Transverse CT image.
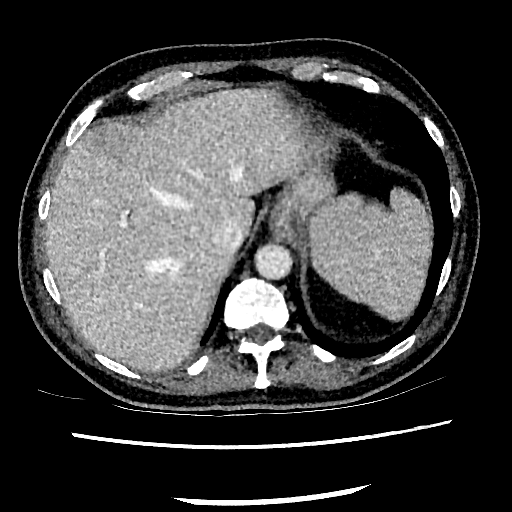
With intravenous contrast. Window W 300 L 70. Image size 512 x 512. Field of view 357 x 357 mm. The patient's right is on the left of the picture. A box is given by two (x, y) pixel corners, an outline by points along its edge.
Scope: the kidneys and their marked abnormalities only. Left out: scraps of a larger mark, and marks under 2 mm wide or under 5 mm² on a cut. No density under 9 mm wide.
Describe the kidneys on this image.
No kidney is on this slice, which lies less than 3 cm above the level of the kidneys.